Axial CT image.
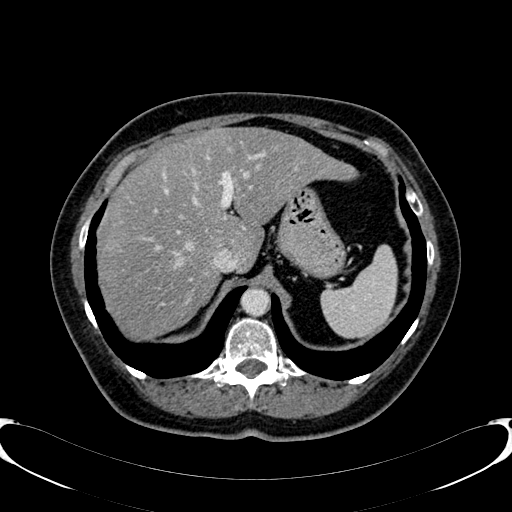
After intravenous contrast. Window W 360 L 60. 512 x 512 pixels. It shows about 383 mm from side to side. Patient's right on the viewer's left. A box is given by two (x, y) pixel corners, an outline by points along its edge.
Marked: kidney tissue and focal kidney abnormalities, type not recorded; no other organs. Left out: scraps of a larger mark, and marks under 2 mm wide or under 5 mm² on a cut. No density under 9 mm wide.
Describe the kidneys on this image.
The slice lies above the level of the kidneys, by less than 3 cm; no kidney tissue is cut.